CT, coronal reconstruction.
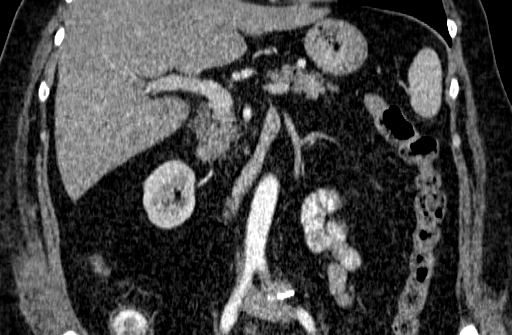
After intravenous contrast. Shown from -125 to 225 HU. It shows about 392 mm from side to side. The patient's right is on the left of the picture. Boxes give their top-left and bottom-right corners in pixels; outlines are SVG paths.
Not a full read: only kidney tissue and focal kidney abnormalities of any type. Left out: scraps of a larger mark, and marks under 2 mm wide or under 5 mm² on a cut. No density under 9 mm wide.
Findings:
Right kidney x1=141 y1=159 x2=197 y2=231. The left kidney is not seen on this cut.
No focal abnormality is marked in the right kidney on this image.